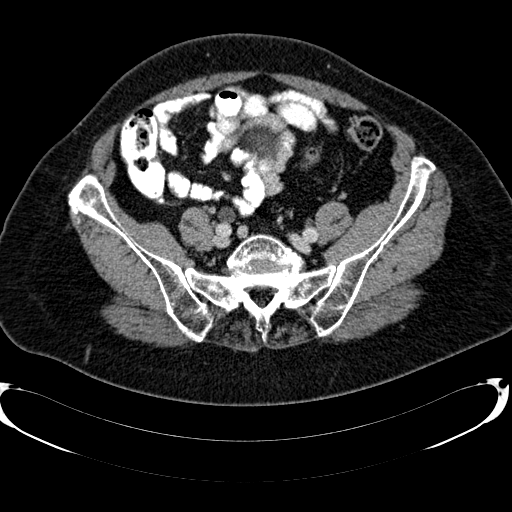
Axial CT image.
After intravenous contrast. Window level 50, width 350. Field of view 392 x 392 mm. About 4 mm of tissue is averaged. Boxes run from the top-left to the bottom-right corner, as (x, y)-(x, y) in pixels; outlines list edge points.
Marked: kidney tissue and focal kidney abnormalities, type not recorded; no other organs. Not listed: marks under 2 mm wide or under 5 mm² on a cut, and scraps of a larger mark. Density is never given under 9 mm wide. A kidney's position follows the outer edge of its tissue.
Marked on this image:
The slice lies below the level of the kidneys, by roughly 7 cm; no kidney tissue is cut.